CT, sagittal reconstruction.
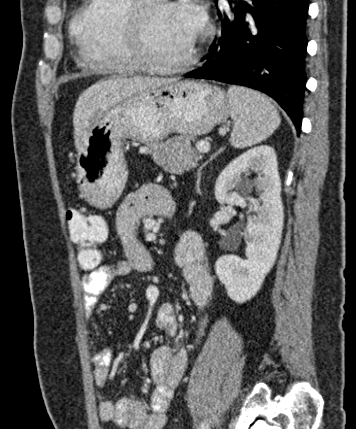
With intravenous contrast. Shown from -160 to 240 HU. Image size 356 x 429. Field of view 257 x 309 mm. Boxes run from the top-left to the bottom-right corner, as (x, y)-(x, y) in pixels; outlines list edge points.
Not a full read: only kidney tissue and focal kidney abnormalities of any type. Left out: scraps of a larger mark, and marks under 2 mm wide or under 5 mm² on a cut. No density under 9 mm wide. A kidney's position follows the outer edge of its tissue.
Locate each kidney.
Left kidney tissue: (213, 143)-(286, 305).
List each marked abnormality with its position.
None to list on this cut.